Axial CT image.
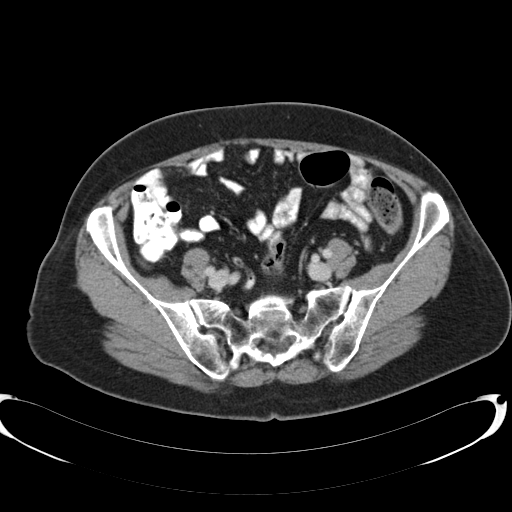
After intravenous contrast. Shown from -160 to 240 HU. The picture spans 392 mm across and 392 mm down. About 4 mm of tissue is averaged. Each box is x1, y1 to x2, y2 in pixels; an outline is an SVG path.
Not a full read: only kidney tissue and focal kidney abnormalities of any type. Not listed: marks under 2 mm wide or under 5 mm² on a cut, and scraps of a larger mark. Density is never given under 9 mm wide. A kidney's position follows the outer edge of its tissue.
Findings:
This slice is roughly 7 cm below the level of the kidneys and shows no kidney.